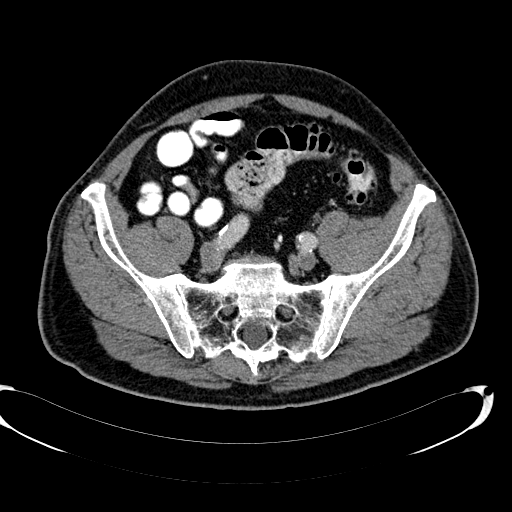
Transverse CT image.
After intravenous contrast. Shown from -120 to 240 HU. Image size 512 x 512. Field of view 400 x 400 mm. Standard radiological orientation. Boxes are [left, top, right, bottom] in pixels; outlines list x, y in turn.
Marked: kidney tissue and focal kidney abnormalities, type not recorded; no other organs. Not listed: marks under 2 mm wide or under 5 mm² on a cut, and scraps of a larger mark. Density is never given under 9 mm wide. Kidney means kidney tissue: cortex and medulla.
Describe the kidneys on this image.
No kidney is on this slice, which lies about 9 cm below the level of the kidney.